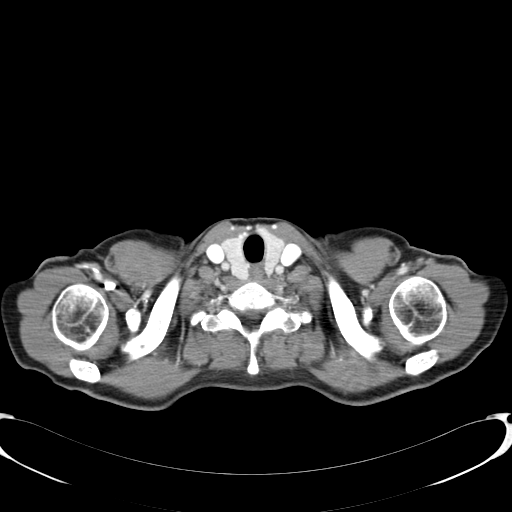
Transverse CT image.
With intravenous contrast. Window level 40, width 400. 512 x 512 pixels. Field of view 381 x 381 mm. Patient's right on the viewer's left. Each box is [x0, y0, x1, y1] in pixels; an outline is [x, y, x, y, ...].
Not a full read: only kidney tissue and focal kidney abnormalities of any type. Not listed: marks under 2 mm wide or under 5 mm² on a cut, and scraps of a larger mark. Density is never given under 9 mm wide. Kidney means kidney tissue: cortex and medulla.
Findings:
No kidney is on this slice, which lies roughly 28 cm above the level of the kidneys.